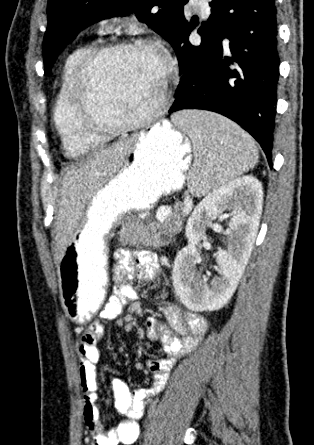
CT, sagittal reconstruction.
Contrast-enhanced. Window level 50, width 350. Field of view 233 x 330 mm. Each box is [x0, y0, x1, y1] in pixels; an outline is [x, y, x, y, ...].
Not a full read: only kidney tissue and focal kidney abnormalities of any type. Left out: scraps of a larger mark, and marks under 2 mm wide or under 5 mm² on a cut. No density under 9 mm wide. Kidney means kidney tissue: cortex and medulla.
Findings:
Left kidney tissue: outline [244, 175, 251, 175, 257, 178, 261, 182, 264, 193, 260, 223, 258, 226, 257, 235, 253, 244, 248, 264, 234, 294, 231, 297, 230, 301, 224, 307, 214, 311, 191, 311, 185, 307, 177, 297, 175, 290, 173, 288, 172, 281, 172, 269, 177, 254, 188, 243, 186, 236, 186, 225, 188, 217, 192, 214, 200, 201, 209, 194, 211, 194, 216, 189, 219, 188, 221, 185, 225, 185, 234, 179].
The left kidney shows no marked abnormality here.